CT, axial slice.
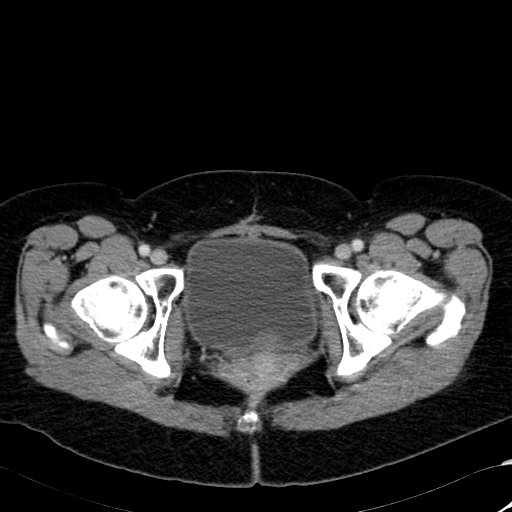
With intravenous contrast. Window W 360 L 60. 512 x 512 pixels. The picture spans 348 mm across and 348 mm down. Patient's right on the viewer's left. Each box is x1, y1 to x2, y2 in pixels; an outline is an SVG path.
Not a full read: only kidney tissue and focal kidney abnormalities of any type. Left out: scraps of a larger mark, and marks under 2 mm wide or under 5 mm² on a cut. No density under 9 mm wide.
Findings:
The slice lies below the level of the kidneys, by roughly 14 cm; no kidney tissue is cut.